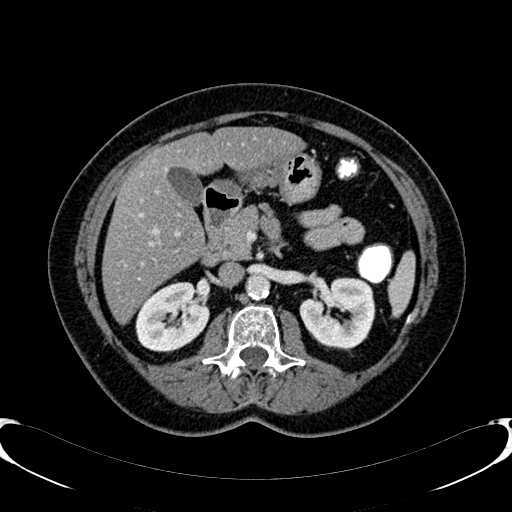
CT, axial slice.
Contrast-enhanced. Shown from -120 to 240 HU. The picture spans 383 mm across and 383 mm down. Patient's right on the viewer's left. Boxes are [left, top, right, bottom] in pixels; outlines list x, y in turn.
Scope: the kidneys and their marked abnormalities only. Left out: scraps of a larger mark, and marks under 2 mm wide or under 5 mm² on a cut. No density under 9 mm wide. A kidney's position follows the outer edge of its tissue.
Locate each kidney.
Right kidney tissue: [134, 280, 211, 354]. Left kidney tissue: [298, 276, 377, 351].
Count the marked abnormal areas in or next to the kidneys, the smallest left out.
None.
No focal abnormality is marked in either kidney on this image.